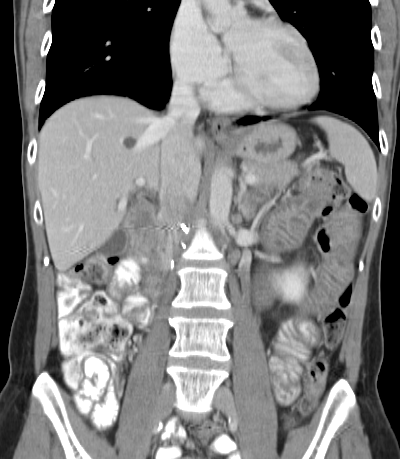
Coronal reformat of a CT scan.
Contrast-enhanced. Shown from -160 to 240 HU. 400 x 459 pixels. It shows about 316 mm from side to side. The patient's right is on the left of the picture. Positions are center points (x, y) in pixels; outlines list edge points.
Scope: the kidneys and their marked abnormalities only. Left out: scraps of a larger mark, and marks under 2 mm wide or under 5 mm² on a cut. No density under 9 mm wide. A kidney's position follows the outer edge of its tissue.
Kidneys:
The right kidney is not seen on this cut. Left kidney tissue: outline (295, 267) (299, 269) (302, 269) (304, 271) (303, 294) (297, 299) (297, 301) (287, 301) (283, 298) (281, 293) (281, 284) (279, 282) (279, 275) (282, 275) (287, 271) (292, 271).
The left kidney shows no marked focal lesion here.